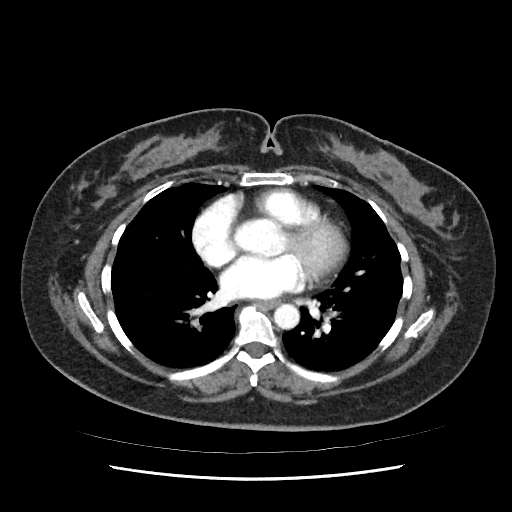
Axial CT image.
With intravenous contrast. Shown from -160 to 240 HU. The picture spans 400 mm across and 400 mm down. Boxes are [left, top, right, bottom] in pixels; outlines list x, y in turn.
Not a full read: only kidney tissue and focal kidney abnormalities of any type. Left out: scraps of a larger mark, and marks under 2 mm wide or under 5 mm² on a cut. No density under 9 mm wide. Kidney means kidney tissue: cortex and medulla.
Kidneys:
This slice is about 10 cm above the level of the kidneys and shows no kidney.